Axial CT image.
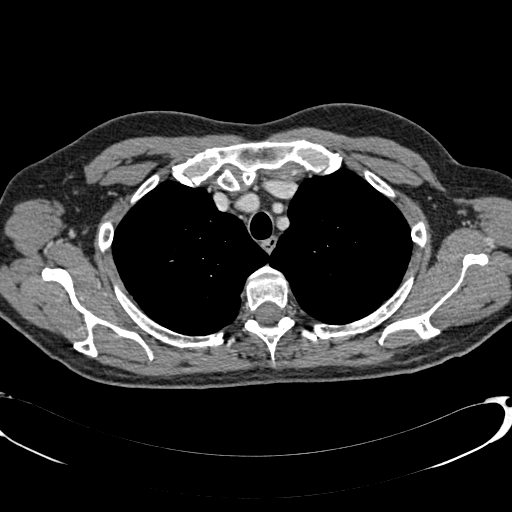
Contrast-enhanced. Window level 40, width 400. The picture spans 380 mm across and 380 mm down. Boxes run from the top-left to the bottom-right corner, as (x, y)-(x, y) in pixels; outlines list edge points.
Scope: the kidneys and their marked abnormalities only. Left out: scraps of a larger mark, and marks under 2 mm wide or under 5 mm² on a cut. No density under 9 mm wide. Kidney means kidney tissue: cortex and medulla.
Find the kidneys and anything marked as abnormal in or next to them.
No kidney is on this slice, which lies roughly 21 cm above the level of the kidneys.